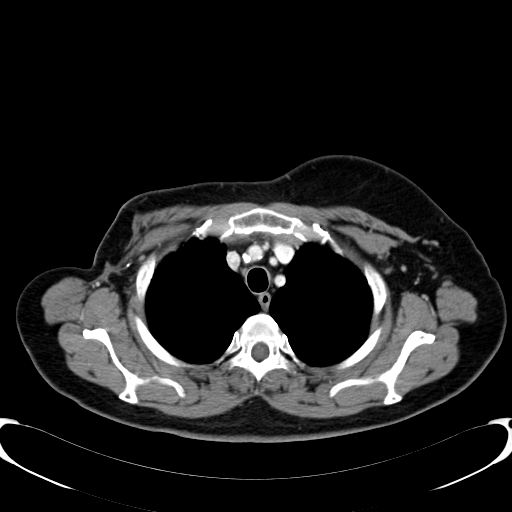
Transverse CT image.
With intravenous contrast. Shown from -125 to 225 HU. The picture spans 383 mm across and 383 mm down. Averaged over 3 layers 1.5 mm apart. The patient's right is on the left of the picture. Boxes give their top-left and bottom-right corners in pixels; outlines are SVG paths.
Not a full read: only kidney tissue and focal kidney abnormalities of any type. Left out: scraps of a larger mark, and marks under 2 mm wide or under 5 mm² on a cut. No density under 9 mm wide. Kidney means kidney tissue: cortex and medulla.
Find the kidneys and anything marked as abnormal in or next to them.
No kidney is on this slice, which lies about 23 cm above the level of the kidneys.